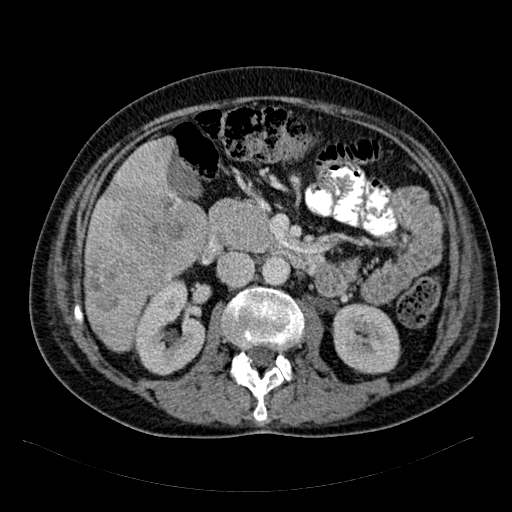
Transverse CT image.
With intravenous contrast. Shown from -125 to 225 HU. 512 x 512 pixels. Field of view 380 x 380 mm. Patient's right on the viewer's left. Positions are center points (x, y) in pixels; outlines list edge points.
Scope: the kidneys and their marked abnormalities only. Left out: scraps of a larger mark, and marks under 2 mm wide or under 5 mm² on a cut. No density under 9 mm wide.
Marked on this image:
Right kidney tissue: outline (171, 282) (177, 282) (182, 286) (184, 285) (185, 304) (183, 304) (180, 312) (179, 319) (181, 320) (181, 323) (178, 320) (165, 327) (166, 327) (162, 336) (162, 343) (166, 347) (170, 348) (173, 346) (177, 346) (182, 341) (183, 319) (196, 320) (205, 329) (205, 340) (199, 352) (183, 367) (174, 372) (158, 375) (154, 374) (141, 363) (137, 346) (137, 331) (138, 327) (141, 324) (144, 313) (151, 302) (157, 294) (167, 284). Left kidney tissue: outline (347, 306) (375, 307) (387, 316) (395, 326) (400, 338) (400, 356) (397, 364) (391, 371) (385, 373) (359, 373) (354, 371) (341, 360) (336, 350) (334, 340) (334, 326) (335, 318) (339, 314) (339, 312) (343, 310) (345, 309) (344, 307), at the level of its lower pole.
No focal abnormality is marked in either kidney on this image.